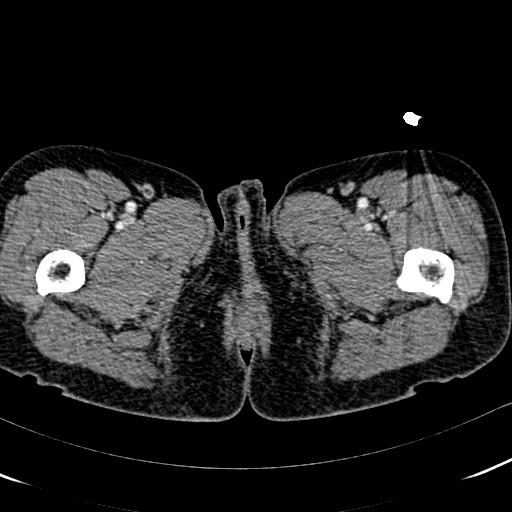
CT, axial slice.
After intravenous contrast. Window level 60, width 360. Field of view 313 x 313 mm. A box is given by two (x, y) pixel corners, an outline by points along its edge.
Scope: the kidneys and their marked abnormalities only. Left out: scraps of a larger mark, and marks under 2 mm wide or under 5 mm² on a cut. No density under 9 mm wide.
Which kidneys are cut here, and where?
No kidney is on this slice, which lies roughly 24 cm below the level of the kidneys.
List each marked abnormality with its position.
None.